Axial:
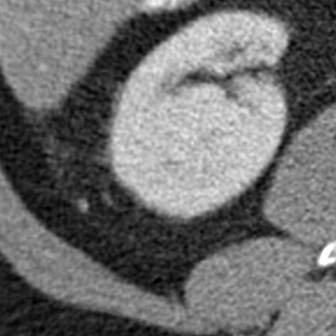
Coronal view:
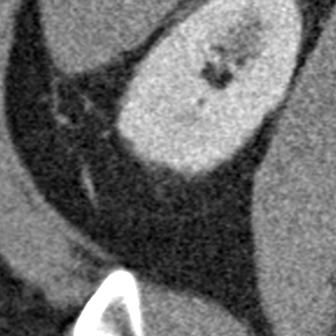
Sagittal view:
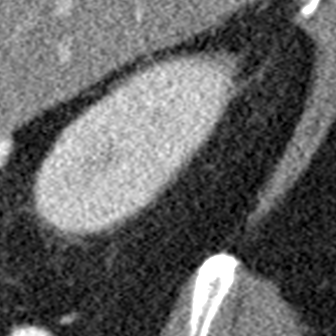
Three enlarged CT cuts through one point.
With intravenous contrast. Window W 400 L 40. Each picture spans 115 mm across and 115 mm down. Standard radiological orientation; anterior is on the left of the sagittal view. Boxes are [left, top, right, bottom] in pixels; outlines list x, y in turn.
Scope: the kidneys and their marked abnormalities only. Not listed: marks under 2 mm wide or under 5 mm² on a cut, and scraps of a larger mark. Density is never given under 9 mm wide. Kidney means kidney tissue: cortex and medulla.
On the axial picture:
Right kidney tissue: outline [218, 12, 253, 12, 257, 16, 276, 19, 282, 24, 282, 27, 286, 29, 288, 36, 286, 49, 274, 62, 267, 62, 264, 58, 248, 56, 242, 47, 233, 47, 231, 51, 222, 58, 221, 66, 211, 65, 190, 70, 178, 85, 182, 88, 216, 86, 221, 89, 225, 100, 230, 102, 241, 102, 245, 99, 246, 93, 256, 82, 271, 79, 274, 80, 279, 87, 282, 101, 285, 103, 285, 120, 282, 122, 282, 128, 274, 154, 270, 157, 266, 166, 257, 174, 257, 176, 232, 200, 214, 208, 207, 214, 193, 217, 166, 214, 158, 208, 144, 202, 142, 198, 130, 189, 126, 182, 115, 173, 114, 132, 120, 91, 127, 84, 133, 70, 137, 68, 143, 59, 158, 45, 171, 39, 173, 35, 181, 32, 199, 19, 209, 17, 213, 13], at the level of its interpolar region.
No focal abnormality is marked in the right kidney on this image.
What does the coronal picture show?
Right kidney tissue: outline [209, 0, 294, 0, 300, 10, 301, 37, 298, 55, 294, 59, 288, 87, 277, 106, 257, 125, 253, 134, 244, 141, 241, 148, 232, 157, 226, 159, 213, 169, 192, 175, 170, 168, 143, 156, 122, 132, 120, 128, 120, 119, 122, 108, 128, 97, 132, 82, 138, 75, 145, 59, 154, 51, 157, 44, 164, 37, 172, 33, 182, 21] (partly outside the picture).
No focal lesion is recorded in the right kidney on this cut.
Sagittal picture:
Right kidney tissue: outline [181, 58, 191, 58, 197, 62, 224, 62, 227, 64, 230, 71, 230, 84, 225, 101, 219, 111, 216, 122, 203, 141, 183, 162, 178, 170, 172, 174, 156, 196, 130, 218, 119, 221, 101, 230, 85, 233, 64, 233, 49, 225, 35, 209, 35, 181, 39, 175, 44, 159, 51, 152, 57, 138, 79, 115, 83, 114, 92, 105, 107, 96, 117, 85, 145, 69, 154, 67, 158, 64, 177, 61].
The right kidney shows no marked focal lesion here.